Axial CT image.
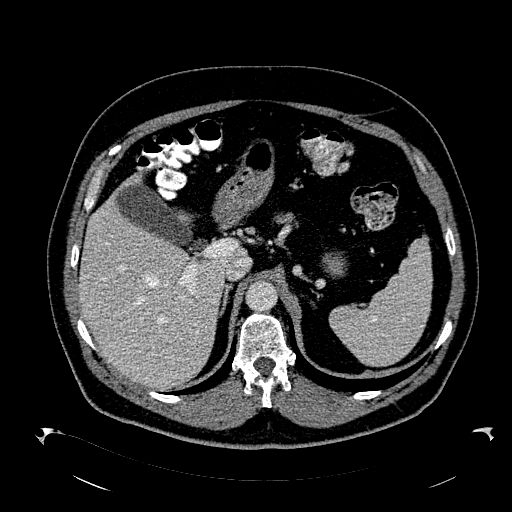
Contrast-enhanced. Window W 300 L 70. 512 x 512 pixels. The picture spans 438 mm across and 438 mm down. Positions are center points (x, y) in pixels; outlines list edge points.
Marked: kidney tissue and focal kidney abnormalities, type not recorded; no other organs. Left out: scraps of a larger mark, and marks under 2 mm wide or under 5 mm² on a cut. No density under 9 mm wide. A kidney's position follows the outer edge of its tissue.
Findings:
No kidney is on this slice, which lies less than 3 cm above the level of the kidneys.